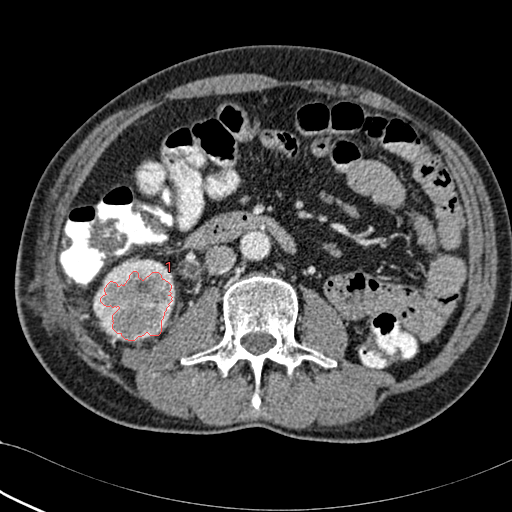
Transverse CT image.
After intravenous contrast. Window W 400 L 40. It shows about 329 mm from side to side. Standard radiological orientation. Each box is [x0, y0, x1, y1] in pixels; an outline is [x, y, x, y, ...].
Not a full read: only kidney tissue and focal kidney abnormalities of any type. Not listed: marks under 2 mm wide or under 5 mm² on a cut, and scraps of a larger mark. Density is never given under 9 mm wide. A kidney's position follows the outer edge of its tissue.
Right kidney tissue: outline [133, 259, 156, 261, 162, 264, 167, 270, 172, 273, 172, 278, 174, 279, 174, 289, 176, 298, 174, 312, 169, 318, 164, 330, 160, 332, 160, 320, 162, 318, 166, 306, 168, 305, 167, 305, 171, 300, 171, 298, 167, 296, 170, 294, 168, 293, 170, 286, 164, 281, 160, 281, 161, 279, 158, 274, 153, 274, 145, 282, 142, 282, 137, 278, 137, 274, 134, 273, 126, 286, 122, 286, 120, 288, 117, 288, 115, 284, 111, 283, 106, 289, 108, 296, 104, 297, 102, 299, 102, 301, 107, 305, 112, 304, 113, 306, 119, 305, 121, 307, 119, 312, 114, 316, 114, 328, 118, 332, 123, 332, 123, 335, 129, 340, 123, 341, 111, 335, 104, 328, 101, 319, 96, 311, 95, 301, 98, 292, 105, 280, 122, 265], cut through its lower third. The left kidney is not seen on this cut.
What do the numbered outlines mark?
1. The right kidney has a focal lesion of 46 mm, mean about 70 HU, darker than the nearby kidney tissue (about 145 HU).